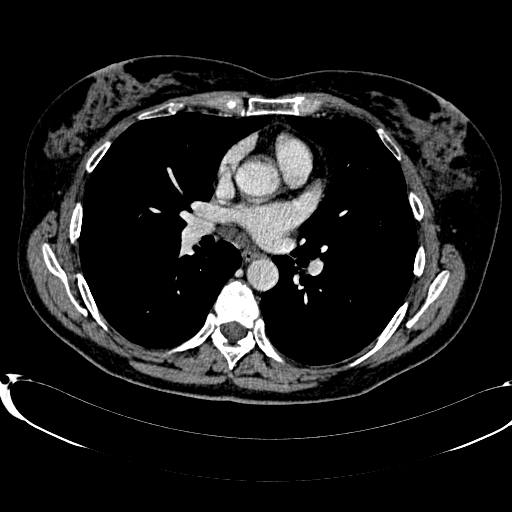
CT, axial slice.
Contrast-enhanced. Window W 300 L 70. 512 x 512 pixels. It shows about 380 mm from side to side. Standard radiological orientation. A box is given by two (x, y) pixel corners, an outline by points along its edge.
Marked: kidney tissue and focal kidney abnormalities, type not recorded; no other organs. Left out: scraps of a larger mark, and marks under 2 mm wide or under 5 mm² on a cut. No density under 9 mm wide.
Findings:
This slice is about 15 cm above the level of the kidneys and shows no kidney.